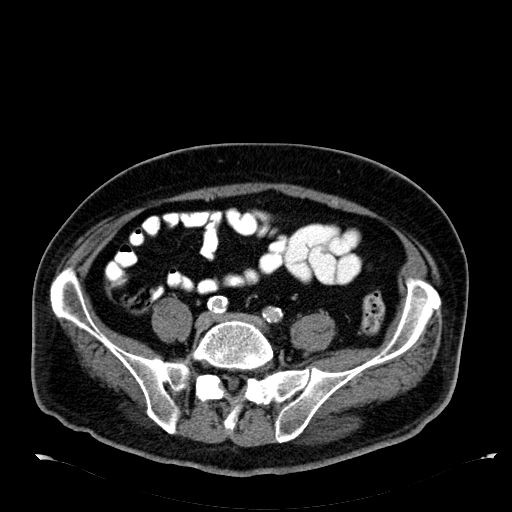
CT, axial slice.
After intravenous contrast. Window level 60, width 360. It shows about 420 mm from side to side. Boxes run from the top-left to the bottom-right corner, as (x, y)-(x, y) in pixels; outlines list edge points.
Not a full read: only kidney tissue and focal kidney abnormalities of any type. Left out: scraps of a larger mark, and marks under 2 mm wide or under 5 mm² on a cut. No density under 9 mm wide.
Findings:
This slice is about 8 cm below the level of the kidneys and shows no kidney.